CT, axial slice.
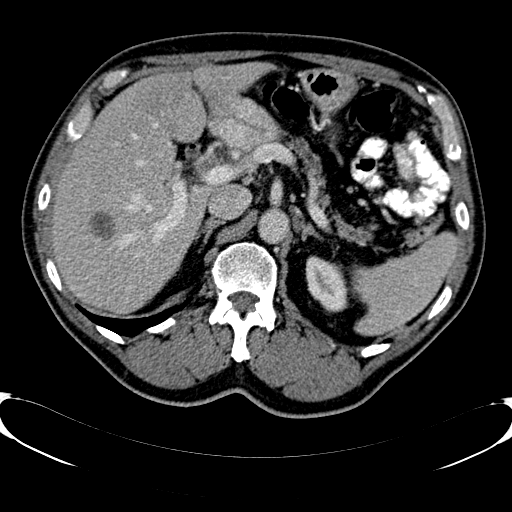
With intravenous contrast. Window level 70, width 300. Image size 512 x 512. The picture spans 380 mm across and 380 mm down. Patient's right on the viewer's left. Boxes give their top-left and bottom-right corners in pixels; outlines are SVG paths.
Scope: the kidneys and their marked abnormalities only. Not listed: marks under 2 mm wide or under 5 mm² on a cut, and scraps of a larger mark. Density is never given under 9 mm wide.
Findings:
The right kidney is not seen on this cut. The left renal parenchyma is at x1=304 y1=253 x2=349 y2=314, cut through its upper pole.
No lesion is recorded in the left kidney on this cut.